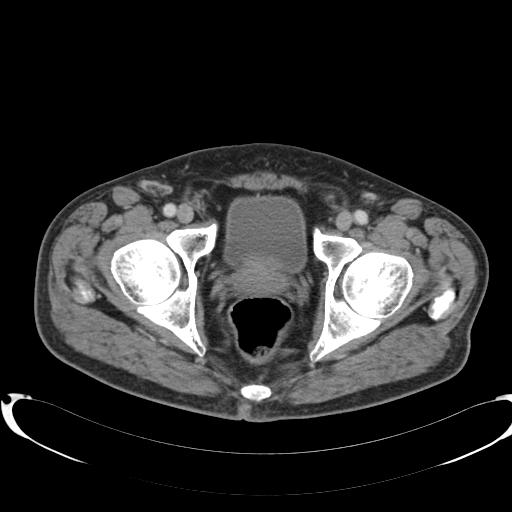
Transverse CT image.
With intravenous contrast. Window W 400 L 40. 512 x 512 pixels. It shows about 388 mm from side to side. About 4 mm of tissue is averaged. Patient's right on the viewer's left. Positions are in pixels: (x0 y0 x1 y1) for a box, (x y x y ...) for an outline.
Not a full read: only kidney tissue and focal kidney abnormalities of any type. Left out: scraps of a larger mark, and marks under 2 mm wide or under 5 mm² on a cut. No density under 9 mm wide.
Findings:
No kidney is on this slice, which lies roughly 15 cm below the level of the kidneys.